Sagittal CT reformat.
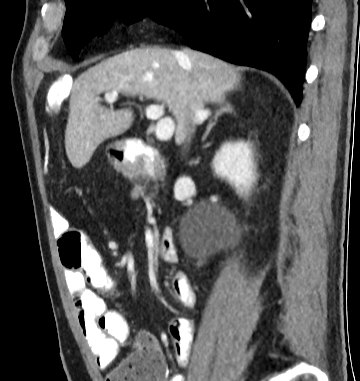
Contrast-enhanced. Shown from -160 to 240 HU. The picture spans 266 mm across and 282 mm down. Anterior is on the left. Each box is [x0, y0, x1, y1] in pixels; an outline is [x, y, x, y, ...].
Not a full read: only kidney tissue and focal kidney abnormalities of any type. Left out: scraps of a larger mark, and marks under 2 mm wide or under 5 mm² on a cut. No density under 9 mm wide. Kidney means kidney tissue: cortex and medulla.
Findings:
Right kidney tissue: outline [234, 141, 249, 142, 253, 148, 254, 160, 257, 165, 257, 180, 255, 182, 253, 190, 248, 196, 241, 195, 233, 185, 226, 180, 220, 178, 215, 173, 214, 169, 214, 158, 216, 153, 225, 143].
No abnormality is recorded in the right kidney on this cut.